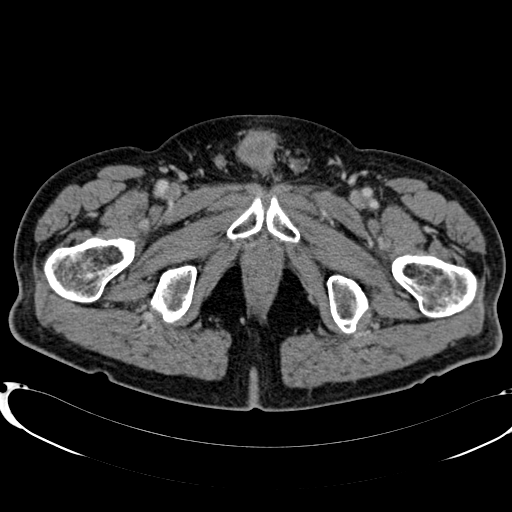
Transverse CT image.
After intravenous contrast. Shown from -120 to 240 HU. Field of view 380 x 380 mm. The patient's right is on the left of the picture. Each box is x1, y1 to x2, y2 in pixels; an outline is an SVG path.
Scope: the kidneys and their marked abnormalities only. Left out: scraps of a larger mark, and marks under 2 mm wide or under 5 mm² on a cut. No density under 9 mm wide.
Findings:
The slice lies below the level of the kidney, by roughly 18 cm; no kidney tissue is cut.